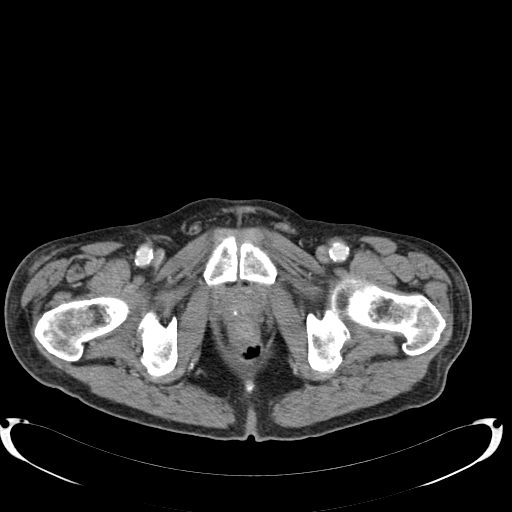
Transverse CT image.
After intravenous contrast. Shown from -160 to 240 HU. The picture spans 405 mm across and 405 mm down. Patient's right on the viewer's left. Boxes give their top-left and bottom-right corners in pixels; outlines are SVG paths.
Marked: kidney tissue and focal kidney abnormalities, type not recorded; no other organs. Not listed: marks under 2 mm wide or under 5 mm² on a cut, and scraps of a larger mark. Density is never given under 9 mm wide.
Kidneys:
No kidney is on this slice, which lies roughly 18 cm below the level of the kidney.